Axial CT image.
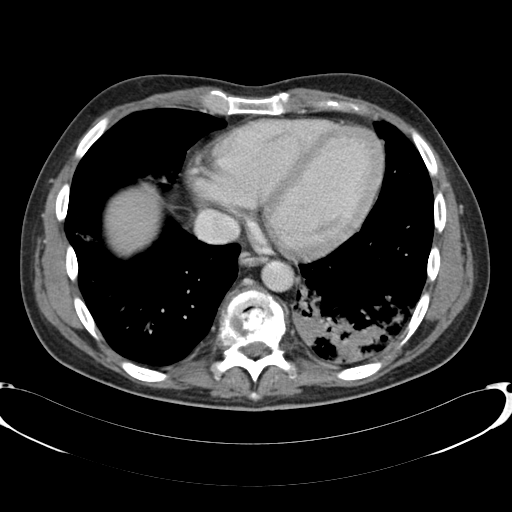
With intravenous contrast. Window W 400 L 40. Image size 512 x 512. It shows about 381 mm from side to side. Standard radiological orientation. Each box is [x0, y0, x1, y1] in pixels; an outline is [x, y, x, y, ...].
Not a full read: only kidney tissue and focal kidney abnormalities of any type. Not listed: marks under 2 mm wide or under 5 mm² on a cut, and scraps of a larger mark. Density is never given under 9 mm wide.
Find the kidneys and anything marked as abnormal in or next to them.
This slice is roughly 6 cm above the level of the kidneys and shows no kidney.